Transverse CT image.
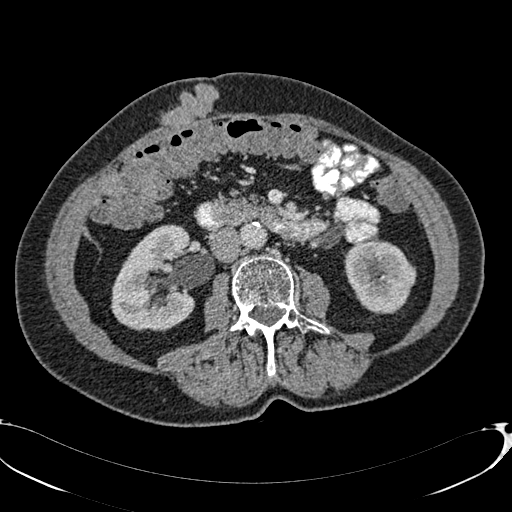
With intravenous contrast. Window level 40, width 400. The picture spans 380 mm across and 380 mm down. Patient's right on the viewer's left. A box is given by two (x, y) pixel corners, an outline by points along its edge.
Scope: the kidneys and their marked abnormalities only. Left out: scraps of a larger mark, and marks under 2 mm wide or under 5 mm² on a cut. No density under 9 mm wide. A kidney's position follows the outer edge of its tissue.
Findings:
Right kidney tissue: (110, 224)-(196, 333). Left kidney tissue: (344, 239)-(417, 315), cut through its lower pole.
No focal abnormality is marked in either kidney on this image.